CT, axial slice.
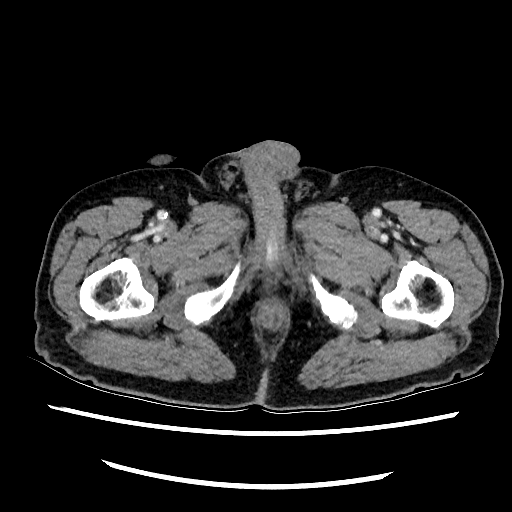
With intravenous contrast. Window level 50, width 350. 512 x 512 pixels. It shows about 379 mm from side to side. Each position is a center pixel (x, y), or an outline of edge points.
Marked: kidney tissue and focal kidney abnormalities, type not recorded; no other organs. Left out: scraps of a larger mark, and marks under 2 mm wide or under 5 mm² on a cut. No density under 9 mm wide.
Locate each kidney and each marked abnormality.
No kidney is on this slice, which lies about 24 cm below the level of the kidneys.